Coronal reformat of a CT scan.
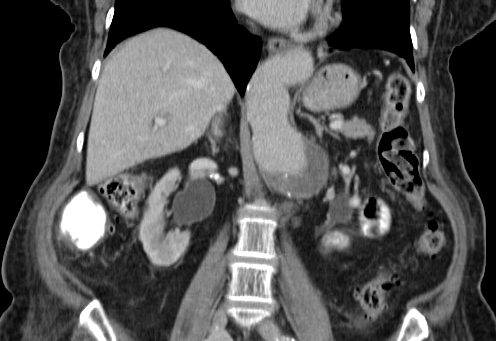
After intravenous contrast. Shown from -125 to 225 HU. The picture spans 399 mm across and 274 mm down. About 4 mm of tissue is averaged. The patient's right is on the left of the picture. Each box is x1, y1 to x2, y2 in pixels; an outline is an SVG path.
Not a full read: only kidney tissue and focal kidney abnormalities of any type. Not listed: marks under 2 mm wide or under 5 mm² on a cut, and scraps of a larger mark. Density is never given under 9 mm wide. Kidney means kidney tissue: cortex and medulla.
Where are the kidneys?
Right kidney tissue: outline M172 169H177L179 175L176 179L174 187L164 208V232L167 234L175 229L187 231L189 233V244L185 252L174 265L170 267H159L155 266L151 262L148 255L145 252L143 244L139 237V228L144 217V214L148 208V201L151 197L155 186Z. No left kidney on this image.
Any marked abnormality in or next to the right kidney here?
None to list on this cut.
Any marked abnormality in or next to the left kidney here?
No.